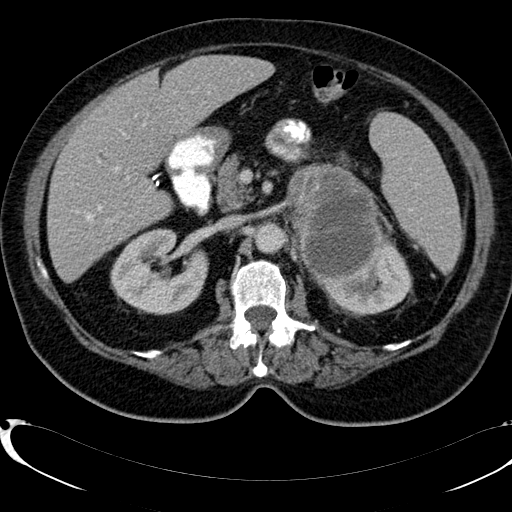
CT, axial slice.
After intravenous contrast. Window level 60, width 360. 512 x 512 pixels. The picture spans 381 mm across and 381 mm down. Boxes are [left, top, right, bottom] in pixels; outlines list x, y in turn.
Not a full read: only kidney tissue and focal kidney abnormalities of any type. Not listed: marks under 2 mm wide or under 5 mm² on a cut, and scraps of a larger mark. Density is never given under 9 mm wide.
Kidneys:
Right kidney tissue: outline [153, 230, 171, 230, 176, 234, 175, 246, 172, 248, 171, 251, 168, 252, 165, 257, 156, 259, 146, 258, 142, 261, 148, 263, 151, 272, 153, 274, 159, 275, 162, 280, 172, 282, 177, 275, 183, 273, 187, 269, 189, 258, 191, 257, 192, 253, 196, 250, 203, 250, 206, 253, 208, 261, 207, 277, 206, 281, 204, 282, 202, 292, 191, 304, 183, 309, 177, 310, 176, 312, 172, 313, 148, 313, 139, 308, 134, 308, 132, 305, 122, 300, 118, 296, 117, 291, 114, 289, 112, 283, 111, 285, 111, 275, 114, 263, 116, 262, 117, 258, 120, 256, 125, 247, 134, 239, 140, 237, 142, 234, 145, 234, 146, 232]; the slice crosses its mid portion. Left kidney tissue: outline [383, 246, 394, 247, 398, 251, 400, 256, 403, 258, 404, 262, 406, 263, 407, 269, 409, 270, 411, 277, 410, 292, 407, 294, 404, 300, 394, 308, 385, 310, 382, 313, 357, 314, 351, 312, 350, 310, 341, 308, 339, 305, 336, 304, 336, 302, 332, 298, 329, 297, 327, 291, 325, 290, 325, 282, 327, 281, 325, 281, 328, 278, 341, 278, 356, 271, 367, 261, 375, 249].
[{"finding": "mass next to the left kidney", "size": "87 x 58 mm", "density": "about 35 HU inside, darker than the nearby kidney tissue (about 95 HU)", "notes": "more likely adrenal than renal", "location": "outline [318, 164, 332, 165, 343, 169, 352, 175, 361, 184, 370, 197, 373, 204, 376, 219, 377, 235, 373, 249, 367, 262, 357, 271, 338, 279, 320, 277, 313, 273, 310, 269, 306, 261, 300, 240, 300, 222, 298, 207, 295, 199, 290, 193, 292, 178, 301, 169, 311, 165]"}]
No lesion is recorded in the right kidney on this cut.